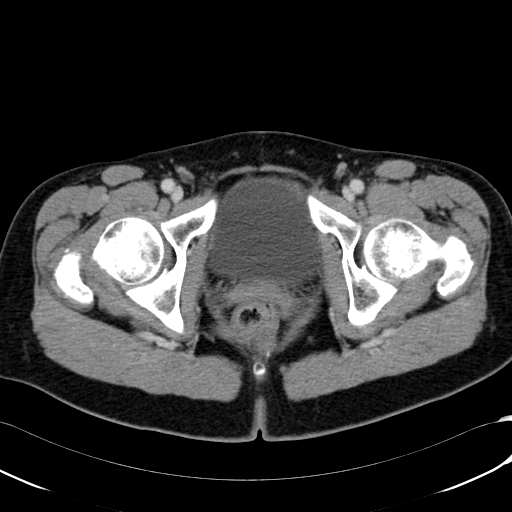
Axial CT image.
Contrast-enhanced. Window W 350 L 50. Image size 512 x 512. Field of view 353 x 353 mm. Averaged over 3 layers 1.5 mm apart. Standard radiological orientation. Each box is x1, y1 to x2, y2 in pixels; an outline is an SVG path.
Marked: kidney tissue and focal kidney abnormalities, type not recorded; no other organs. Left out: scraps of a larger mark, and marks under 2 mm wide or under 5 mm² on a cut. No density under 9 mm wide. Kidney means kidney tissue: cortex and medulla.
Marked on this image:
This slice is about 18 cm below the level of the kidneys and shows no kidney.